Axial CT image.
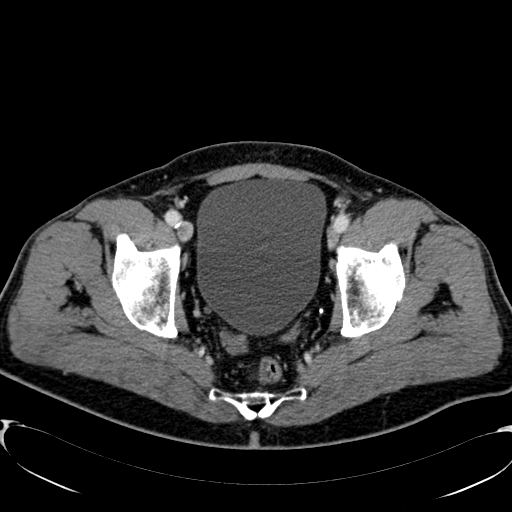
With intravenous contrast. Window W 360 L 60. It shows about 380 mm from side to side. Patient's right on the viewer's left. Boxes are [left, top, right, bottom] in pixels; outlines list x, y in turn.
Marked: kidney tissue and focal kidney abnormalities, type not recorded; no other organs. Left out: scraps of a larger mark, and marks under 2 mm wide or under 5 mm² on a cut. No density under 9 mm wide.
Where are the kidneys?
The slice lies below the level of the kidney, by roughly 15 cm; no kidney tissue is cut.
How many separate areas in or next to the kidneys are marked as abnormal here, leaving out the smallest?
None.